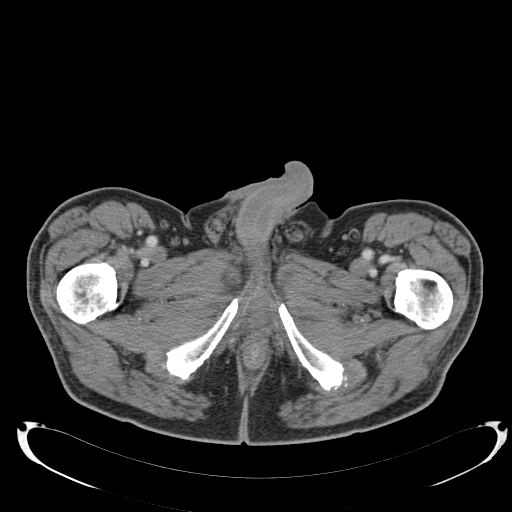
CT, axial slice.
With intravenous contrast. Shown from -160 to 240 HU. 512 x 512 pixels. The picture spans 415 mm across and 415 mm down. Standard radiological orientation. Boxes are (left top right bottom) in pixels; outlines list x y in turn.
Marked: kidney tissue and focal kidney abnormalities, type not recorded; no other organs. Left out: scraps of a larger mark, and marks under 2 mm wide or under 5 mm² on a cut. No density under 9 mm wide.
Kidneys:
No kidney is on this slice, which lies about 22 cm below the level of the kidneys.